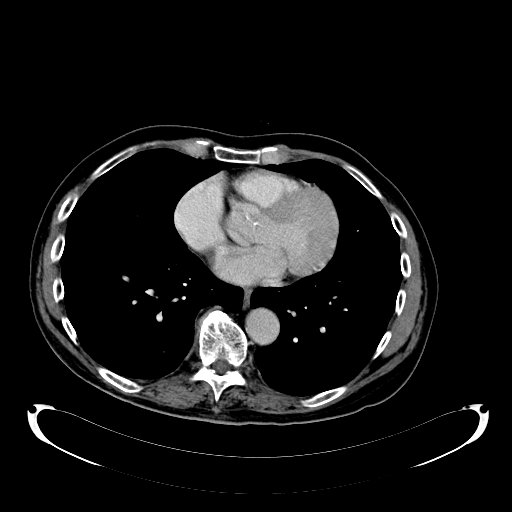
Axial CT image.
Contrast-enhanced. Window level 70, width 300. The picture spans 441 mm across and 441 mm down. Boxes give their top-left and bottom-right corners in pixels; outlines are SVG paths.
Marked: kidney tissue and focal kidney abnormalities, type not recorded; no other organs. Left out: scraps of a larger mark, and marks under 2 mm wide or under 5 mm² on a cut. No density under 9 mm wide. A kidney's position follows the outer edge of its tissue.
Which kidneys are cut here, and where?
This slice is roughly 8 cm above the level of the kidneys and shows no kidney.
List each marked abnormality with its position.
None.